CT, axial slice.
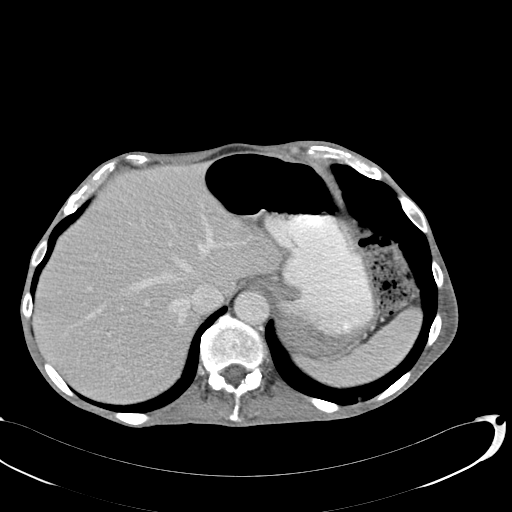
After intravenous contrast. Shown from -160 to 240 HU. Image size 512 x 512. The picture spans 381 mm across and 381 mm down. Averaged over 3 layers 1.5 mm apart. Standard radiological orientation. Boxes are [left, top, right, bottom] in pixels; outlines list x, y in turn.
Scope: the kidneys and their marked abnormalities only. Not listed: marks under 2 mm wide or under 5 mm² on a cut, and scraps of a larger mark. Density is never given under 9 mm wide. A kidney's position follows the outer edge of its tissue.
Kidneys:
This slice is about 7 cm above the level of the kidney and shows no kidney.